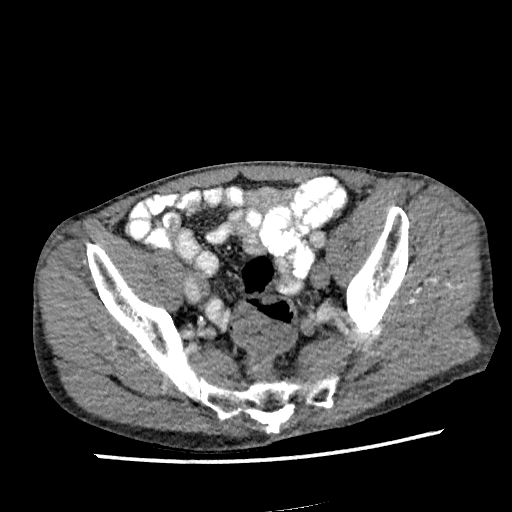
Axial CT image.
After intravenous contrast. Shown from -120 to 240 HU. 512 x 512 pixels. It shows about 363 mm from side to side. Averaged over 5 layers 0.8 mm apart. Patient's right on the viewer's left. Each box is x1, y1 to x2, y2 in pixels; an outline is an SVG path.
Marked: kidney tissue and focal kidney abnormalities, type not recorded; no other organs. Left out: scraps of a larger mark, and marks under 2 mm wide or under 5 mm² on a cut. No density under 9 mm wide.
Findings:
The slice lies below the level of the kidneys, by about 9 cm; no kidney tissue is cut.